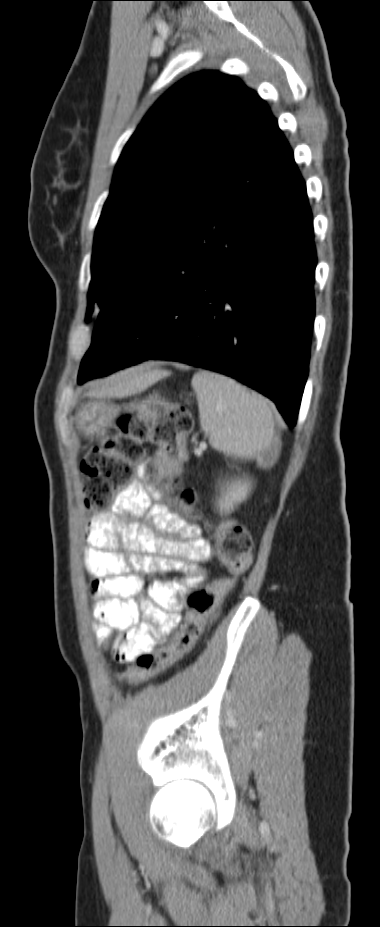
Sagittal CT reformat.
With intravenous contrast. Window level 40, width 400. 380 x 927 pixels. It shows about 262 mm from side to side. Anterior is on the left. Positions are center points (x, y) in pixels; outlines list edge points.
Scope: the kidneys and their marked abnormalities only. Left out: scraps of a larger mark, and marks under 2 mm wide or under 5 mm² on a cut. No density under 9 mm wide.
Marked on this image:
Left kidney tissue: outline (235, 480) (243, 480) (248, 482) (250, 485) (250, 490) (248, 495) (237, 506) (227, 512) (222, 512) (218, 508) (216, 501) (226, 490) (228, 485).
No focal abnormality is marked in the left kidney on this image.